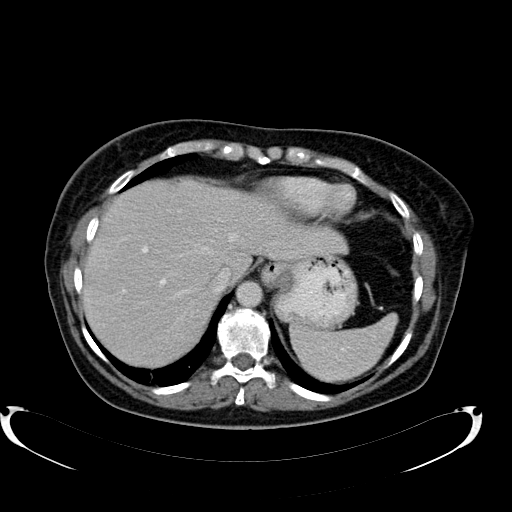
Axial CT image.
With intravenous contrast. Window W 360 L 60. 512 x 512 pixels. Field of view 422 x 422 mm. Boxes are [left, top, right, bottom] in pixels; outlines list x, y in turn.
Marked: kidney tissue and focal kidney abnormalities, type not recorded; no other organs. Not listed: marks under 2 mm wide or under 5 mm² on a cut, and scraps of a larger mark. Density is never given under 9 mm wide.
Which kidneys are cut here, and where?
This slice is roughly 3 cm above the level of the kidneys and shows no kidney.
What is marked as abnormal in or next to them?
None.